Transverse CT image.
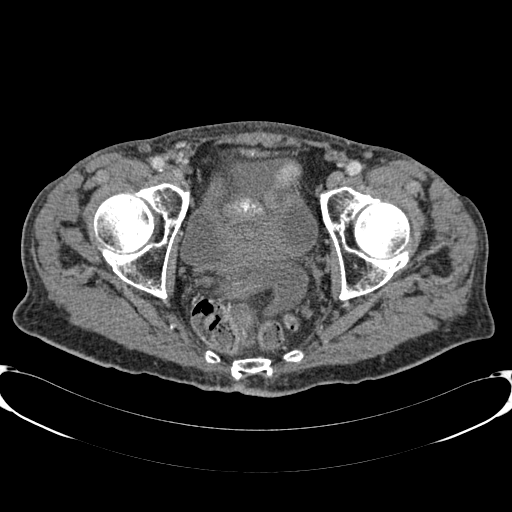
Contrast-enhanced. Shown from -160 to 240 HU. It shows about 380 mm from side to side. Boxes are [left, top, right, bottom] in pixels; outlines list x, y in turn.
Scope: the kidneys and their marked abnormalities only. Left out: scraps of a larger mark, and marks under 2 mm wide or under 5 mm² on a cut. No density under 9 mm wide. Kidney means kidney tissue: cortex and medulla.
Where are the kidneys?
This slice is about 18 cm below the level of the kidneys and shows no kidney.
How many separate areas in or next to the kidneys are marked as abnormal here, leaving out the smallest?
None.